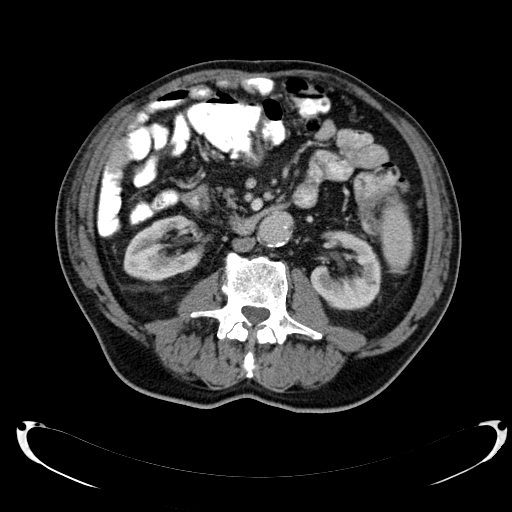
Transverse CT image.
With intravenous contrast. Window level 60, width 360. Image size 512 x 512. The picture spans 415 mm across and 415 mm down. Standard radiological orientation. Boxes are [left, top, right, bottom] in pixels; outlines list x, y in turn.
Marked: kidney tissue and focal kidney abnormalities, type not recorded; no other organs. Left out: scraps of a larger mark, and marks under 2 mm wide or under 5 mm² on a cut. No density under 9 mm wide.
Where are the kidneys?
Right kidney tissue: [122, 214, 206, 283]. Left kidney tissue: [309, 229, 383, 312], at the level of its mid portion.
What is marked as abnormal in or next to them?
Lesion of the left kidney, at [372, 280, 377, 285]; smaller than 5 mm in this plane.
No focal abnormality is marked in the right kidney on this image.